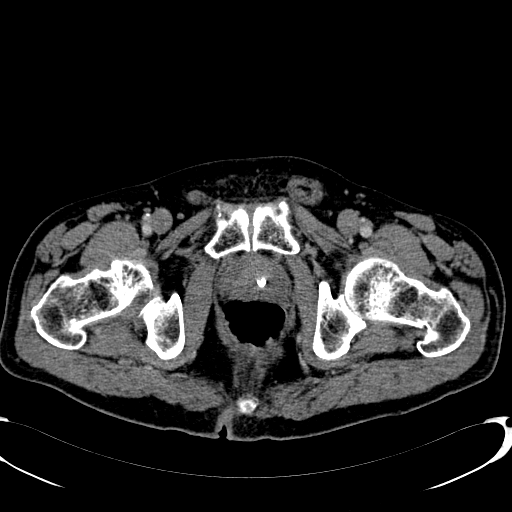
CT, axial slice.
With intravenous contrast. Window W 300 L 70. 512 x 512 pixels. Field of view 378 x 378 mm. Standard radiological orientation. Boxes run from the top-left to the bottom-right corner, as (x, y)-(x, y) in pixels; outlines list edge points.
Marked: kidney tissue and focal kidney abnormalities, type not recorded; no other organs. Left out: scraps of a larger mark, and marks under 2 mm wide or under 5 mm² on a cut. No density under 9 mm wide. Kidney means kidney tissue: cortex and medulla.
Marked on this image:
The slice lies below the level of the kidneys, by about 16 cm; no kidney tissue is cut.